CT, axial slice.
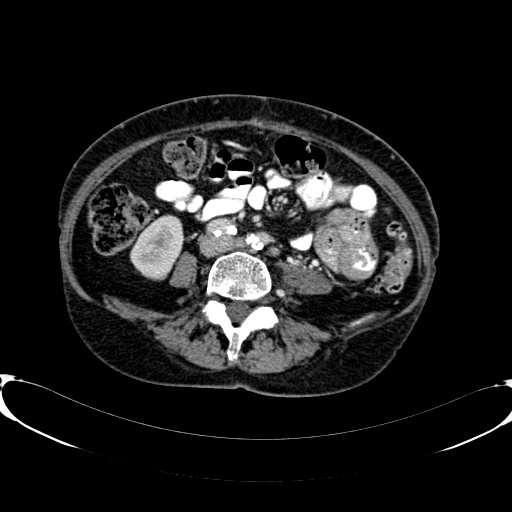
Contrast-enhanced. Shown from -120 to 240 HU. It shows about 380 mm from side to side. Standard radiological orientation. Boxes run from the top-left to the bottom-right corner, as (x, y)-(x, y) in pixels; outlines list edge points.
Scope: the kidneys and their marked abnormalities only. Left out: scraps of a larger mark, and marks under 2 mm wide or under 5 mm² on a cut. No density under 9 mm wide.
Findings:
The right renal parenchyma is at (129, 214)-(185, 281); the slice crosses its lower pole. No left kidney on this image.